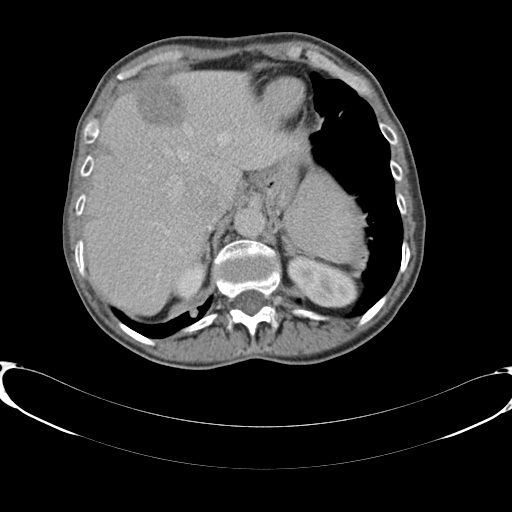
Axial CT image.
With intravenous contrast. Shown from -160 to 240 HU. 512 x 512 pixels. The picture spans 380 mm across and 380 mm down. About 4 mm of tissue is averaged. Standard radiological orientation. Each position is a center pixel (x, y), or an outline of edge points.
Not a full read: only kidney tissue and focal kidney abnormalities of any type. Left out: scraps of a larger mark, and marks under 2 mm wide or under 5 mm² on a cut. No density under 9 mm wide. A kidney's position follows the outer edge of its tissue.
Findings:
Right kidney tissue: outline (198, 263) (204, 264) (206, 267) (205, 278) (203, 279) (201, 290) (199, 291) (198, 294) (193, 299) (190, 300) (189, 302) (186, 302) (184, 299) (179, 298) (175, 294) (174, 286) (175, 283) (177, 282) (177, 280) (181, 277) (182, 274) (185, 273) (187, 269) (193, 267) (194, 265) (196, 265), at the level of its upper third. Left kidney tissue: outline (296, 259) (311, 259) (320, 262) (348, 277) (354, 285) (354, 292) (352, 297) (340, 307) (323, 306) (317, 303) (289, 276) (288, 267) (291, 262), at the level of its upper third.
No lesion is recorded in either kidney on this cut.